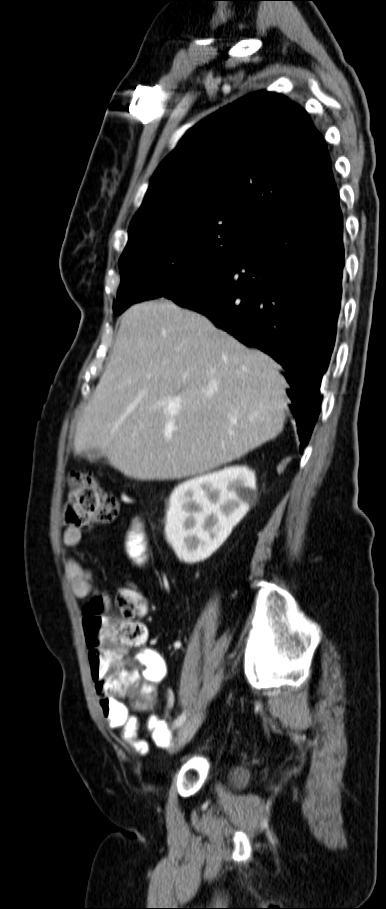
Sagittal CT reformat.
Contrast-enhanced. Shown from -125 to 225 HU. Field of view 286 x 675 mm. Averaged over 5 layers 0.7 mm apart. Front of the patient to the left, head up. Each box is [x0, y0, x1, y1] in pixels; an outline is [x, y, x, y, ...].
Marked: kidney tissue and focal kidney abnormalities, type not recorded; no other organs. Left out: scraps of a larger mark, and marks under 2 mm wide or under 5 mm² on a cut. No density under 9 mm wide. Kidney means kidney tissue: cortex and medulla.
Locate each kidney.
Right kidney tissue: outline [232, 464, 248, 465, 254, 475, 256, 491, 245, 487, 240, 489, 237, 493, 237, 496, 243, 502, 250, 505, 249, 509, 246, 512, 243, 519, 212, 554, 196, 562, 186, 562, 180, 560, 166, 534, 168, 520, 167, 513, 173, 492, 182, 483, 192, 478, 212, 473, 227, 465].
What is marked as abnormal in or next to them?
- The right kidney has an abnormality of 16 x 13 mm, posterior part, at [236, 486, 258, 506].